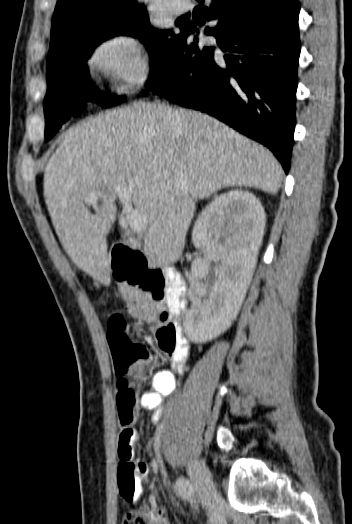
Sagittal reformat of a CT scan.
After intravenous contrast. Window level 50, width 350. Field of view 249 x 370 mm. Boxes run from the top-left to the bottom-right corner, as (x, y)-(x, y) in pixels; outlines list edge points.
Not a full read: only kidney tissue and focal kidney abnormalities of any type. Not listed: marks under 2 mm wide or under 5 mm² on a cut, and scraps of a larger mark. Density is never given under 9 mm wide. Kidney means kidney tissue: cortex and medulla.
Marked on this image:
Right kidney tissue: outline (235, 189) (245, 189) (247, 191) (250, 191) (257, 201) (263, 206) (263, 211) (266, 217) (264, 222) (262, 246) (260, 249) (256, 274) (243, 300) (242, 307) (237, 313) (235, 320) (232, 324) (221, 335) (218, 335) (214, 339) (210, 340) (205, 344) (195, 344) (186, 335) (184, 335) (182, 330) (182, 321) (188, 311) (188, 308) (198, 308) (202, 305) (197, 303) (200, 299) (199, 293) (211, 292) (211, 287) (217, 281) (216, 266) (221, 265) (222, 263) (220, 261) (210, 261) (208, 263) (209, 267) (207, 269) (209, 273) (206, 274) (203, 277) (204, 279) (200, 282) (202, 286) (198, 286) (197, 279) (192, 270) (195, 266) (193, 263) (198, 263) (199, 261) (202, 261) (204, 258) (198, 255) (196, 252) (197, 249) (194, 246) (194, 227) (197, 222) (198, 216) (206, 206) (221, 195) (224, 195) (228, 191) (233, 191).
No focal abnormality is marked in the right kidney on this image.